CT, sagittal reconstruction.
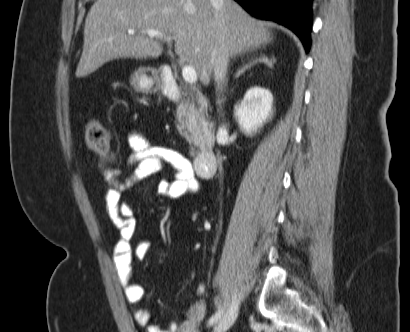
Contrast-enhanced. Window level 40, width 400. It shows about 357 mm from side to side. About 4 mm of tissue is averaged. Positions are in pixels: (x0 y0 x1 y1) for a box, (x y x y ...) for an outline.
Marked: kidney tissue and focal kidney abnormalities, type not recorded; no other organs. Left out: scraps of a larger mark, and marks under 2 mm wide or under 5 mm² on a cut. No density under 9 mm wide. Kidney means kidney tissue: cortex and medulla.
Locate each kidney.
Right kidney tissue: (233 84 274 137).
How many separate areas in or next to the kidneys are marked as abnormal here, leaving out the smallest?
None.
The right kidney shows no marked lesion here.